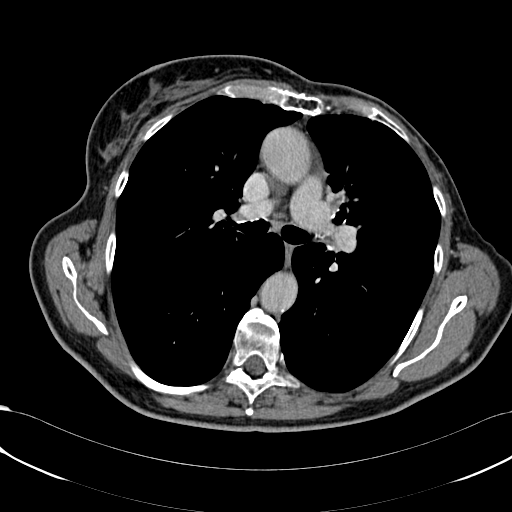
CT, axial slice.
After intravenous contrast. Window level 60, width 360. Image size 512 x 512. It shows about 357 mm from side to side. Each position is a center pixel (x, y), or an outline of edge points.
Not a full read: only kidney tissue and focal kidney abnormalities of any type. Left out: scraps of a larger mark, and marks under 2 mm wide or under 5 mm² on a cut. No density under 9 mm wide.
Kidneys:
No kidney is on this slice, which lies about 18 cm above the level of the kidneys.